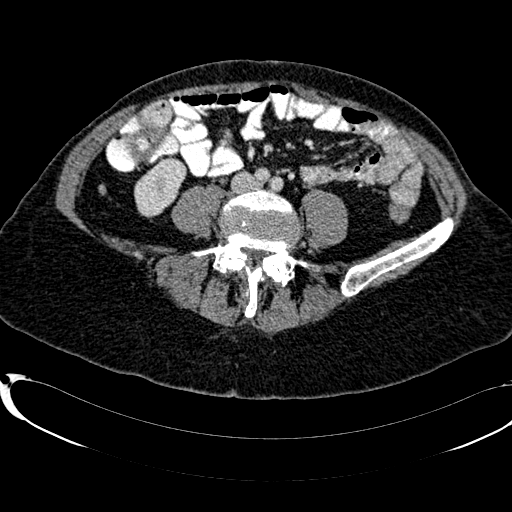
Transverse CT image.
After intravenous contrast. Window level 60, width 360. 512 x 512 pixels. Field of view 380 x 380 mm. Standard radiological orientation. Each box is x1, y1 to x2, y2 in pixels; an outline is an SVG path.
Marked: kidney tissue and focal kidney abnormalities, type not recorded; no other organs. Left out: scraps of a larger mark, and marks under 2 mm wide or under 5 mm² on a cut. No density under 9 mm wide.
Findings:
The right renal parenchyma is at x1=133 y1=157 x2=188 y2=219, cut through its lower third. No left kidney on this image.
The right kidney shows no marked focal abnormality here.